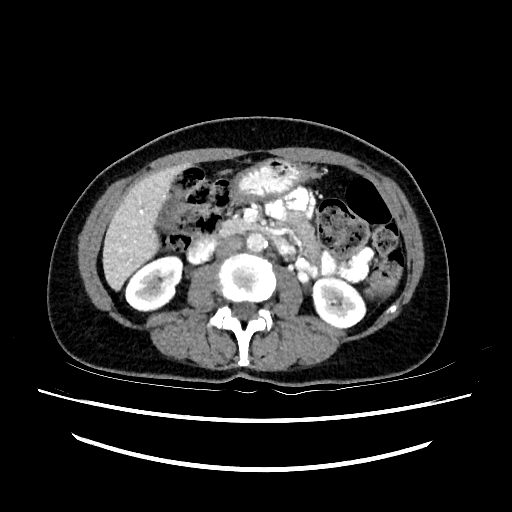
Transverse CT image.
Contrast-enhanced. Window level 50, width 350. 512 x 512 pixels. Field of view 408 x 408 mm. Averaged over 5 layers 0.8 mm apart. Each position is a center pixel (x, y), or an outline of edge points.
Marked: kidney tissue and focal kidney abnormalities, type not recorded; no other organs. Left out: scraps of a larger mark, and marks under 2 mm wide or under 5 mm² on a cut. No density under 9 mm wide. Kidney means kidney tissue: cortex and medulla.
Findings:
Right kidney tissue: outline (167, 256) (176, 256) (183, 264) (181, 281) (174, 286) (175, 293) (173, 298) (155, 310) (142, 311) (133, 308) (126, 299) (126, 288) (130, 280) (147, 265); the slice crosses its lower pole. Left kidney tissue: outline (322, 278) (336, 278) (347, 283) (357, 292) (365, 306) (365, 313) (361, 321) (351, 327) (337, 328) (331, 326) (332, 324) (330, 323) (320, 317) (314, 302) (314, 288) (316, 282); the slice crosses its lower pole.
No lesion is recorded in either kidney on this cut.